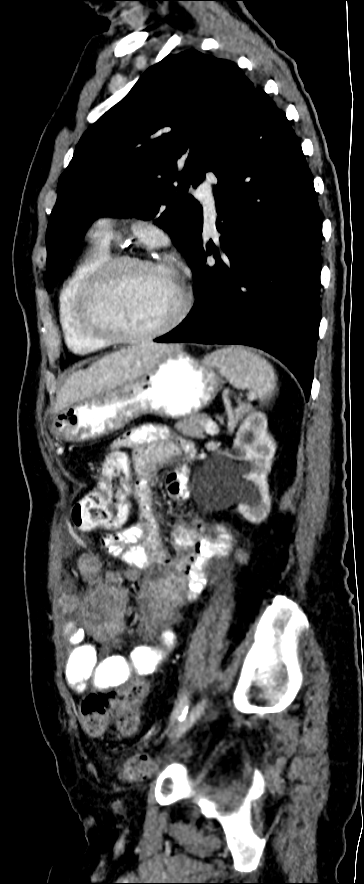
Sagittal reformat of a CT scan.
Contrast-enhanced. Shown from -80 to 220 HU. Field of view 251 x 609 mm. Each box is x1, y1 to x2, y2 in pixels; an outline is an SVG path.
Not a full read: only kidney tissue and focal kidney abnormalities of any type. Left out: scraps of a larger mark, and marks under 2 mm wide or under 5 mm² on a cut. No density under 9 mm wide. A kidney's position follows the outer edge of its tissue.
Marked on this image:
Left kidney x1=232 y1=410 x2=276 y2=524.
No lesion is recorded in the left kidney on this cut.